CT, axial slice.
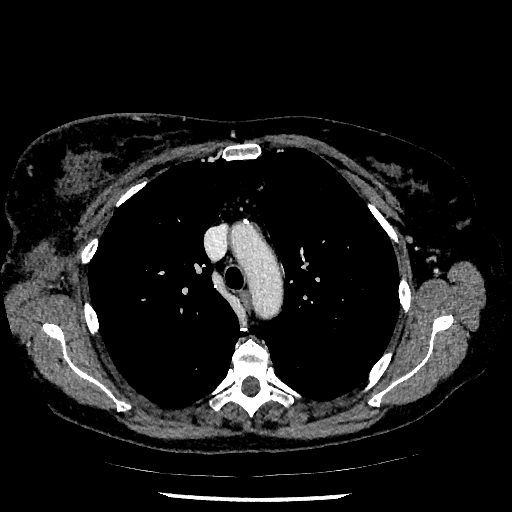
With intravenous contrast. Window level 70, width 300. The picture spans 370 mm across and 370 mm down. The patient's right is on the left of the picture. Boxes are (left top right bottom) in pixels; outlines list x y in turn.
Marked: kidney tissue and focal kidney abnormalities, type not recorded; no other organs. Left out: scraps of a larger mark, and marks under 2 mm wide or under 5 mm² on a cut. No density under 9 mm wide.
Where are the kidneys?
The slice lies above the level of the kidneys, by about 19 cm; no kidney tissue is cut.
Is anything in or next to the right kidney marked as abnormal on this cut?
No.
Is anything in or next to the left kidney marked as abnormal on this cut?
No.